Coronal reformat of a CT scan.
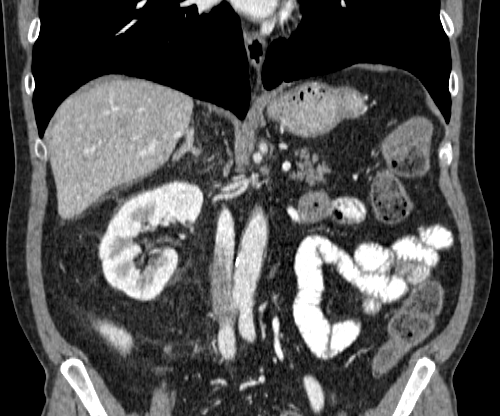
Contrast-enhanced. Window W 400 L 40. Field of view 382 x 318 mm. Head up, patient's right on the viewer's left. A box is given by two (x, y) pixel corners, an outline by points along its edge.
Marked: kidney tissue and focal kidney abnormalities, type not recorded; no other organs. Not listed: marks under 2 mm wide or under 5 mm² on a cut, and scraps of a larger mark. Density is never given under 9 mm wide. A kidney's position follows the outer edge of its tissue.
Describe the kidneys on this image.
Right kidney (97, 181)-(205, 303). The left kidney is absent.
Lesion of the right kidney, medial mid portion, 5 x 5 mm, at (183, 219)-(192, 227).